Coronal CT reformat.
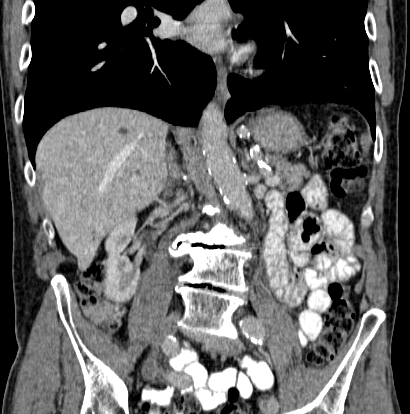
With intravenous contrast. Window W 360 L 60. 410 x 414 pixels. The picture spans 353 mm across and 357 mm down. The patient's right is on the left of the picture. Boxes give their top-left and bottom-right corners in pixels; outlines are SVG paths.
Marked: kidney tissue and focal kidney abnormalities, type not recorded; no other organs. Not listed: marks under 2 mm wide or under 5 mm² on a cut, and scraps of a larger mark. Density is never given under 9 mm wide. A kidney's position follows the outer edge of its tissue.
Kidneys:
Right kidney tissue: x1=100 y1=216 x2=142 y2=303. The left kidney is not seen on this cut.
| Finding | Site and notes | Size | Density | Location |
|---|---|---|---|---|
| focal lesion, right kidney | medial part | 6 by 4 mm | - | x1=132 y1=264 x2=139 y2=273 |